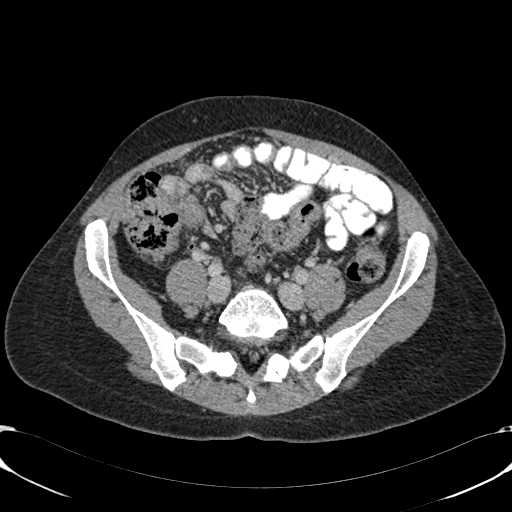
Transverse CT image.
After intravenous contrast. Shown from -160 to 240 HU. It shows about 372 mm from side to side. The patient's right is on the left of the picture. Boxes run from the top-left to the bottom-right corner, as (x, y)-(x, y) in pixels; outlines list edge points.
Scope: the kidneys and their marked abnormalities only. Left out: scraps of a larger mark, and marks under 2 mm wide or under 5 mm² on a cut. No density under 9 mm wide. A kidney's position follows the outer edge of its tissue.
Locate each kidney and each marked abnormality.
The slice lies below the level of the kidneys, by roughly 5 cm; no kidney tissue is cut.